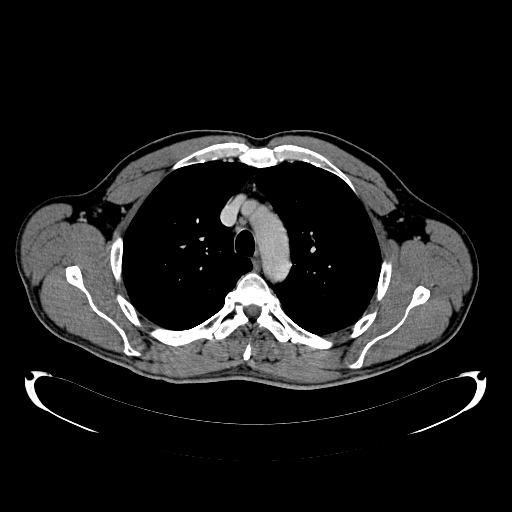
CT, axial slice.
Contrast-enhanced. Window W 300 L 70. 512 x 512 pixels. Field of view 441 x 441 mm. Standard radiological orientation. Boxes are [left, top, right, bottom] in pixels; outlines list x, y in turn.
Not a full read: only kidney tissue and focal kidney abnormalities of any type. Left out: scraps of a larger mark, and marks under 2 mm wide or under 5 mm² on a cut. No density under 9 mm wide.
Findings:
The slice lies above the level of the kidneys, by about 22 cm; no kidney tissue is cut.